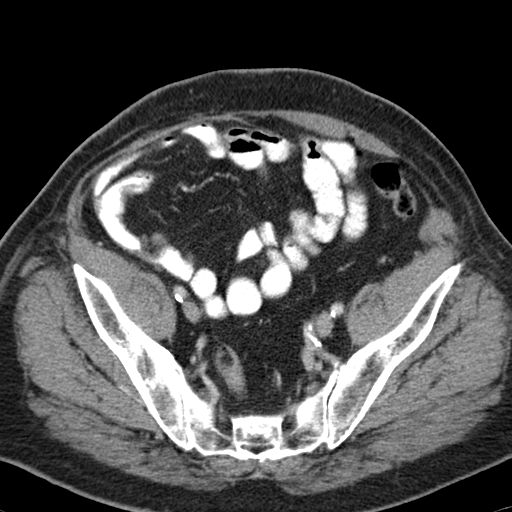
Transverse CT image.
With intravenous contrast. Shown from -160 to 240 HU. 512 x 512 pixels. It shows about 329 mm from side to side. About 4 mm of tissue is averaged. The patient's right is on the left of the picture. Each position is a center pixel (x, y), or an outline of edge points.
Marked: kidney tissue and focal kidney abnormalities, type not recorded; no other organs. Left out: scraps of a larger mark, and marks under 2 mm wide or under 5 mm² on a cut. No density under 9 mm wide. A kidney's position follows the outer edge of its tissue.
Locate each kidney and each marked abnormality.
The slice lies below the level of the kidneys, by about 9 cm; no kidney tissue is cut.